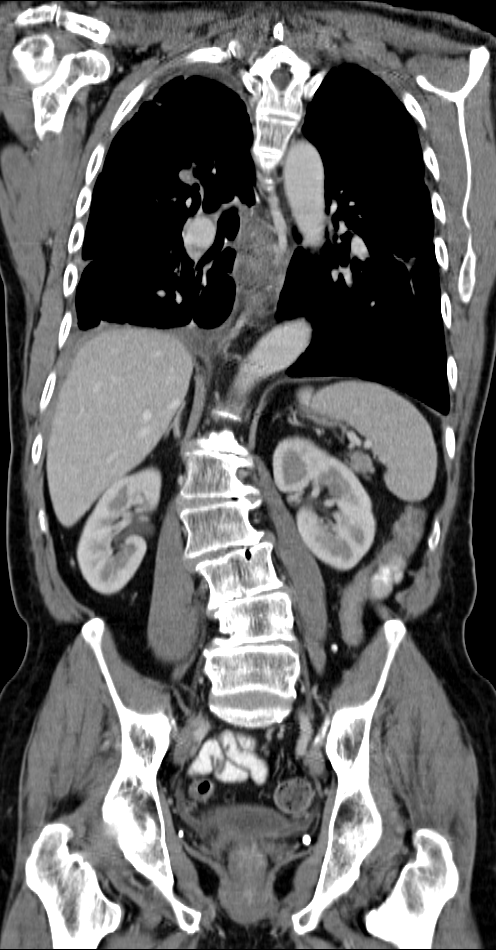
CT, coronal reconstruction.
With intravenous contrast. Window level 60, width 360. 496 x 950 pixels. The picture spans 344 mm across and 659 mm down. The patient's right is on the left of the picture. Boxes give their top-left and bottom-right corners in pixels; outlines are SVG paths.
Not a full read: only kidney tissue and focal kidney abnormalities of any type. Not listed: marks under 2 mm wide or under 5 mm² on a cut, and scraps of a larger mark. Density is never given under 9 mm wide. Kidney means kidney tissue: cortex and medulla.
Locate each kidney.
Right kidney x1=74 y1=470 x2=162 y2=597. The left renal parenchyma is at x1=271 y1=437 x2=376 y2=572.
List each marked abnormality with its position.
No focal abnormality is recorded in either kidney on this cut.